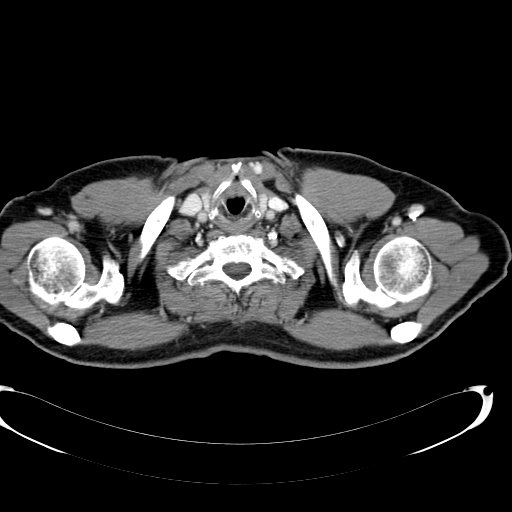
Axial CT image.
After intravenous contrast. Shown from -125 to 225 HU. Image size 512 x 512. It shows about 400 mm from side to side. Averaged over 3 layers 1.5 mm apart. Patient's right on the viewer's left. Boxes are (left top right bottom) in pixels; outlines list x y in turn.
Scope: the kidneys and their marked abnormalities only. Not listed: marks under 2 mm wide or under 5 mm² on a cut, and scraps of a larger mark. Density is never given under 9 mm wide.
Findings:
This slice is about 30 cm above the level of the kidney and shows no kidney.